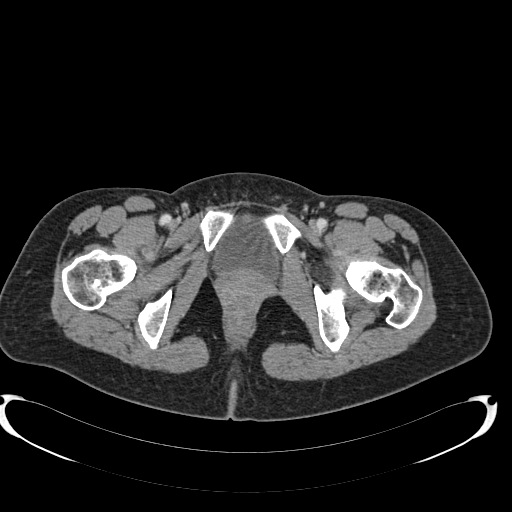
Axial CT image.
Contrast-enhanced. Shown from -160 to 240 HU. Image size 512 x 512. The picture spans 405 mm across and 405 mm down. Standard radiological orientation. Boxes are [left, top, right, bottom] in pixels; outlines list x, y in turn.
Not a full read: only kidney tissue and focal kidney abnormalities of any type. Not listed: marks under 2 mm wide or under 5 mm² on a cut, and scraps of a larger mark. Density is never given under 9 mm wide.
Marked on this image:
No kidney is on this slice, which lies about 20 cm below the level of the kidney.